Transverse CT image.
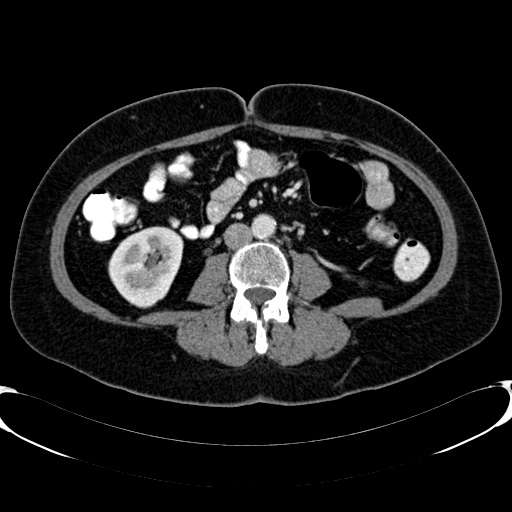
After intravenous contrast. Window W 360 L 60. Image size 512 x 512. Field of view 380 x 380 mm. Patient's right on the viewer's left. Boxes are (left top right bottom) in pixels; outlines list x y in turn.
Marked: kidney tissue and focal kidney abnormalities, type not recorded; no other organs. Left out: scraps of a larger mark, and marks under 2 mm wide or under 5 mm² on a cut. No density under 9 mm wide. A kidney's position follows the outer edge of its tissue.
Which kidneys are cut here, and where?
The right renal parenchyma is at (106 224 186 310); the slice crosses its lower third. The left kidney is not seen on this cut.
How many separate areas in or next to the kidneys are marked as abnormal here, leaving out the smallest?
None.
No focal abnormality is recorded in the right kidney on this cut.